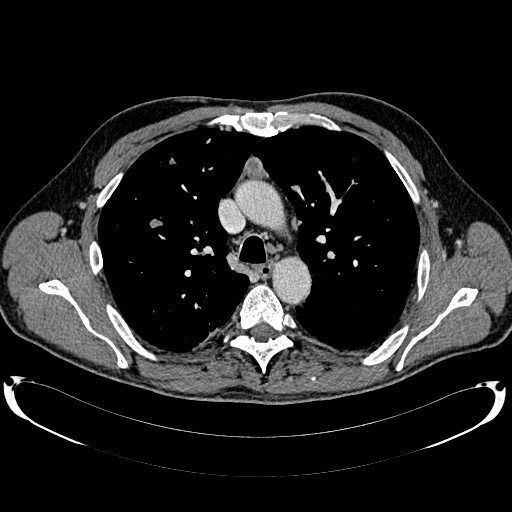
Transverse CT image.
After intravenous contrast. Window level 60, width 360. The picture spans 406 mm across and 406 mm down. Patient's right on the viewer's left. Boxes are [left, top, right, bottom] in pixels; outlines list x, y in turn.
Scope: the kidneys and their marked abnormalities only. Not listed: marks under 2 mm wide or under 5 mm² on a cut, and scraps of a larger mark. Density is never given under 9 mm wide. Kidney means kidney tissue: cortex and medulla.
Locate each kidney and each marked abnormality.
The slice lies above the level of the kidneys, by roughly 20 cm; no kidney tissue is cut.